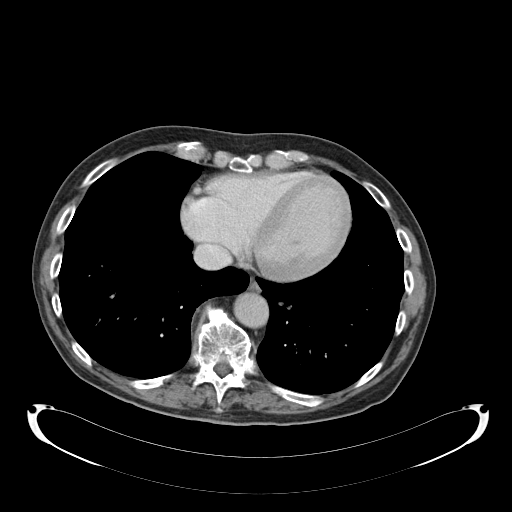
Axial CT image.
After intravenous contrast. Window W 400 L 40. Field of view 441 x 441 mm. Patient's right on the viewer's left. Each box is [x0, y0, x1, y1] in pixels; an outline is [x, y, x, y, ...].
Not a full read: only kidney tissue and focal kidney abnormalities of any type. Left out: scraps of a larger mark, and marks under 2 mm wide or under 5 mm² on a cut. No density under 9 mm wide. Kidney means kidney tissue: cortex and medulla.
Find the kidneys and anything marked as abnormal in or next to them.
No kidney is on this slice, which lies roughly 5 cm above the level of the kidneys.